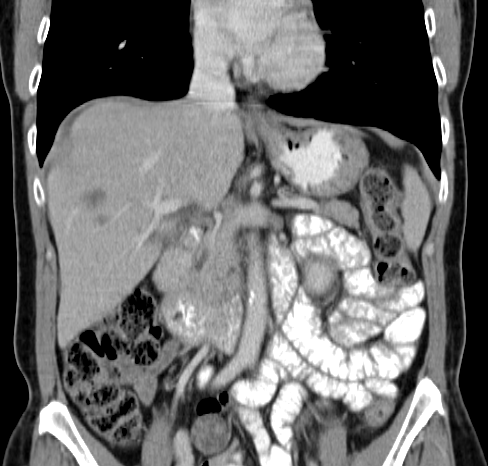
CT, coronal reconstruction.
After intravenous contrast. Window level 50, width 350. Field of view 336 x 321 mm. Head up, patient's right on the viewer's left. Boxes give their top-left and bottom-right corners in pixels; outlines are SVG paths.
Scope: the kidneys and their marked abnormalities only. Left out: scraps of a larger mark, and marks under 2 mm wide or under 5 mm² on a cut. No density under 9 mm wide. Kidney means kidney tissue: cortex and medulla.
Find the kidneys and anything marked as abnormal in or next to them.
No right kidney on this image. Left kidney tissue: x1=303 y1=259 x2=336 y2=294.
No focal abnormality is marked in the left kidney on this image.